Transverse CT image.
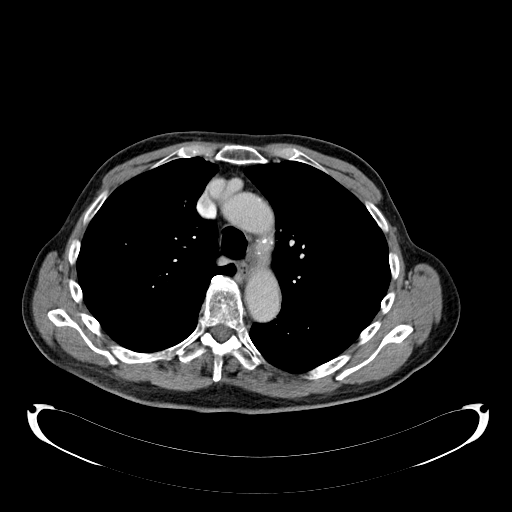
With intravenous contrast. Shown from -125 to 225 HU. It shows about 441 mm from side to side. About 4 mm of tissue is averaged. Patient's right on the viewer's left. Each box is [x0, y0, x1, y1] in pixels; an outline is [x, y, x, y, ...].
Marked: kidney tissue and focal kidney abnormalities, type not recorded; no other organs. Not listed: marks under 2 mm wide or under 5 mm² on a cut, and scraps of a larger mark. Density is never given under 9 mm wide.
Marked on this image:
The slice lies above the level of the kidneys, by about 18 cm; no kidney tissue is cut.